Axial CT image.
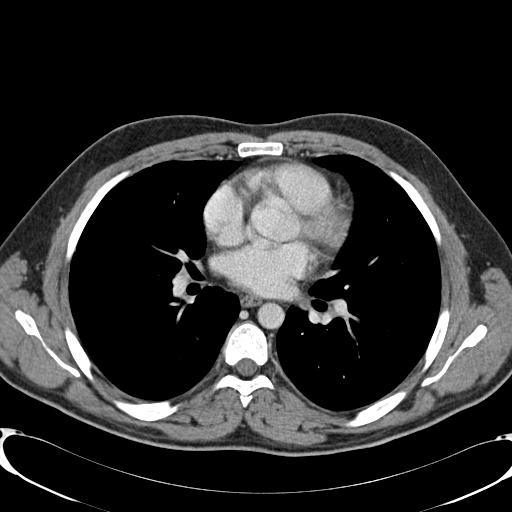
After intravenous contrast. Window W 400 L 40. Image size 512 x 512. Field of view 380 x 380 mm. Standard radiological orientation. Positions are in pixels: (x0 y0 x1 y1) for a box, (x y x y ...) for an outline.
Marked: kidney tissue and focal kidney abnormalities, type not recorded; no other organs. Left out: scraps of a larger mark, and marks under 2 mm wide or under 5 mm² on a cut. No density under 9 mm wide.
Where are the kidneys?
The slice lies above the level of the kidneys, by roughly 12 cm; no kidney tissue is cut.
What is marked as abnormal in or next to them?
None.